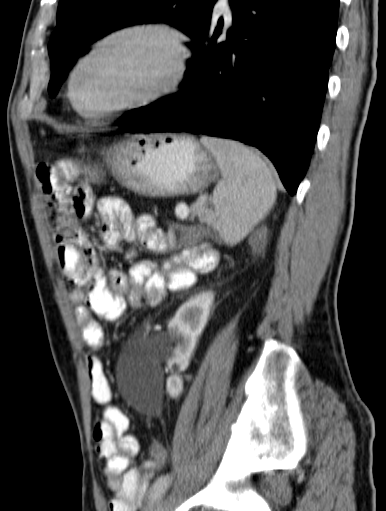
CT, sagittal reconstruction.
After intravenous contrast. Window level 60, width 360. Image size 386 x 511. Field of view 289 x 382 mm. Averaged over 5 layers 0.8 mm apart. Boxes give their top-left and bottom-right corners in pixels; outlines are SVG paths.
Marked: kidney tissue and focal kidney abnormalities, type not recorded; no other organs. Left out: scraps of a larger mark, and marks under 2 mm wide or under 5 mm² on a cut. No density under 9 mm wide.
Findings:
Left kidney x1=165 y1=289 x2=215 y2=397.
The left kidney has a focal abnormality of 7 x 5 mm, at x1=171 y1=362 x2=180 y2=374.